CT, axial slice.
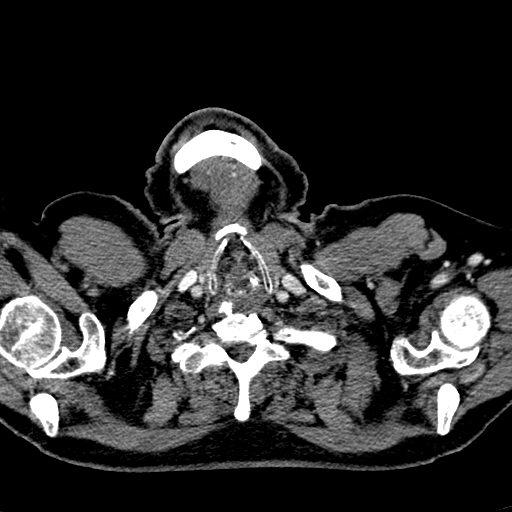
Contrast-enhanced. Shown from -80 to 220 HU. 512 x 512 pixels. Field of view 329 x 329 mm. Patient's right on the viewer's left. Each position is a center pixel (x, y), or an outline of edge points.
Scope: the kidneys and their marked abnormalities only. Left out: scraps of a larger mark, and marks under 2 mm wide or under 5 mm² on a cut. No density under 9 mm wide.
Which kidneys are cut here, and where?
No kidney is on this slice, which lies about 24 cm above the level of the kidneys.
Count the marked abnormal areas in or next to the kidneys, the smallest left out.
None.